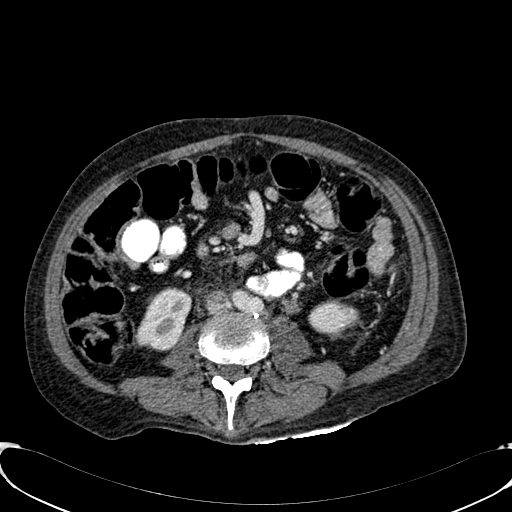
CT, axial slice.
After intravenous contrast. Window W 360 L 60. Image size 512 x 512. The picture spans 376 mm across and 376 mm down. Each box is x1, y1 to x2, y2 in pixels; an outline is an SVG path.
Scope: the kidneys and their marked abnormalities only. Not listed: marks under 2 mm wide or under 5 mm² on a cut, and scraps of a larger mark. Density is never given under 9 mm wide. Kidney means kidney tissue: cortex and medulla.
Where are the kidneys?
Right kidney tissue: outline M172 288L179 290L183 294L189 295L192 299V307L187 314L185 324L182 328V331L177 341L171 348L165 350L151 347L148 344L140 343L138 339V328L142 324L149 308L161 292Z, at the level of its lower pole. Left kidney tissue: outline M326 304H336L345 308L355 310L357 312V317L351 324L338 332L334 334L325 333L314 328L311 324L310 318L312 313L317 308Z, cut through its lower pole.
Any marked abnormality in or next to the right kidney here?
No. No focal abnormality is marked in the right kidney on this image.
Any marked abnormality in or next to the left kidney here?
No. No focal lesion is recorded in the left kidney on this cut.